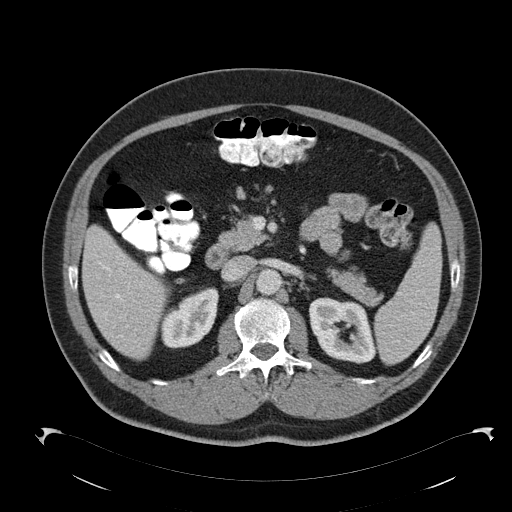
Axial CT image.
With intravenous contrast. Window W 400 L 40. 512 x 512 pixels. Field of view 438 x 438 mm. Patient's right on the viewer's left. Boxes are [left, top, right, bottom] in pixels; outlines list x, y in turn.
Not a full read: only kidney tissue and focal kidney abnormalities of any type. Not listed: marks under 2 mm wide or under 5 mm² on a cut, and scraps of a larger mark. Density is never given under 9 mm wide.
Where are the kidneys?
Right kidney [161, 286, 221, 350], cut through its upper pole. Left kidney [307, 296, 376, 365].
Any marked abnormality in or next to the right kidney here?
No. The right kidney shows no marked abnormality here.
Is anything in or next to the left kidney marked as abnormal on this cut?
No. No abnormality is recorded in the left kidney on this cut.